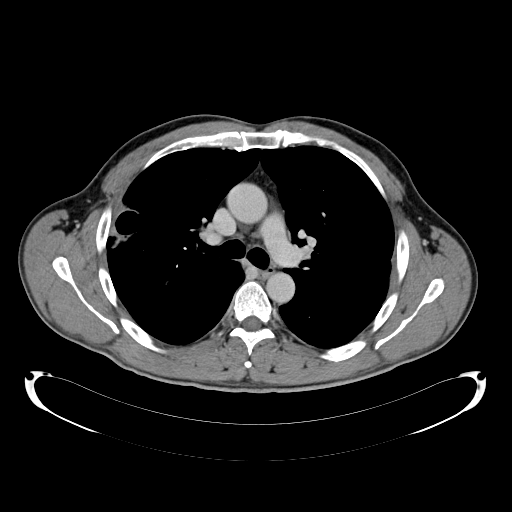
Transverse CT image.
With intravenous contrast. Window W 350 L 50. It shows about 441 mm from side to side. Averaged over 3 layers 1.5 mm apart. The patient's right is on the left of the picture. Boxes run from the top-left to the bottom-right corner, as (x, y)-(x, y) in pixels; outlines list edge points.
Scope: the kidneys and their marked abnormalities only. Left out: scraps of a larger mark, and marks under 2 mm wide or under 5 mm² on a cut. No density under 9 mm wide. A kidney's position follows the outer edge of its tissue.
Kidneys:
This slice is about 18 cm above the level of the kidneys and shows no kidney.